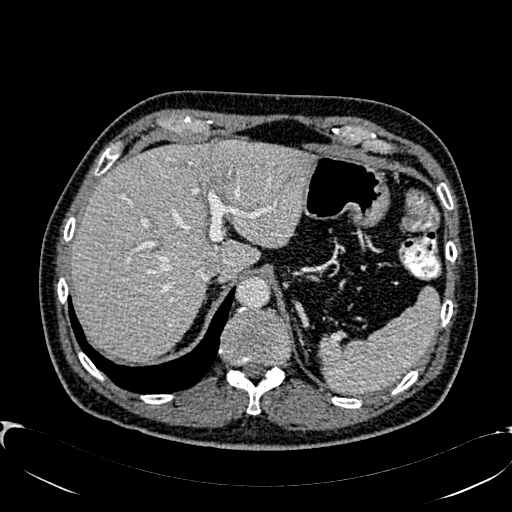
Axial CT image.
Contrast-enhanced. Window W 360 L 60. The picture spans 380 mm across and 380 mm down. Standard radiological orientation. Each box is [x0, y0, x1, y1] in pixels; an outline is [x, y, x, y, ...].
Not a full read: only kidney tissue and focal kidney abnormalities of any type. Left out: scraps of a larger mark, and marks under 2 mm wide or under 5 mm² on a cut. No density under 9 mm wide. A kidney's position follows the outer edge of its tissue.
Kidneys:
No kidney is on this slice, which lies less than 3 cm above the level of the kidney.